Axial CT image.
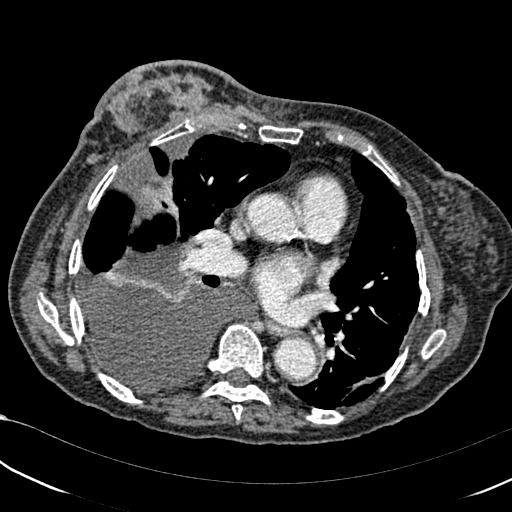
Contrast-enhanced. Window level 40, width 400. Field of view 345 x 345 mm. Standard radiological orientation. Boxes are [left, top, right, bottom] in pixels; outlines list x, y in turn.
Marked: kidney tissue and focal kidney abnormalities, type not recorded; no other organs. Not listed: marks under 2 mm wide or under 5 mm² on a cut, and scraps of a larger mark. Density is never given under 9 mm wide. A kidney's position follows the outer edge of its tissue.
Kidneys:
This slice is roughly 11 cm above the level of the kidney and shows no kidney.